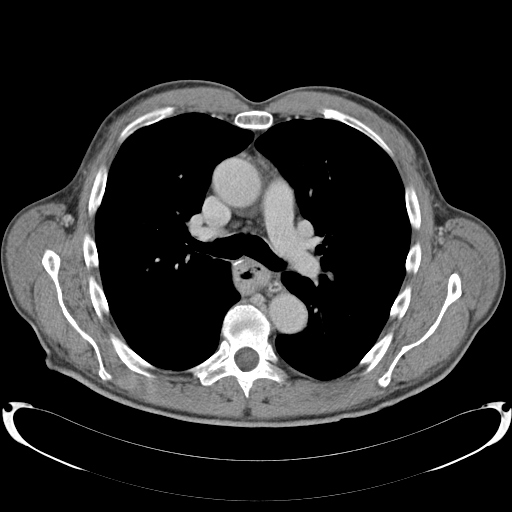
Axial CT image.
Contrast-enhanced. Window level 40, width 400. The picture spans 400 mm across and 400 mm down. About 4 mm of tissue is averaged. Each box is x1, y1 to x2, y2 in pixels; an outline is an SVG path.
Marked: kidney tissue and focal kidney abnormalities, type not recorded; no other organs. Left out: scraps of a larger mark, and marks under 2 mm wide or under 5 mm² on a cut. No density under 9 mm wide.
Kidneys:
No kidney is on this slice, which lies roughly 11 cm above the level of the kidneys.